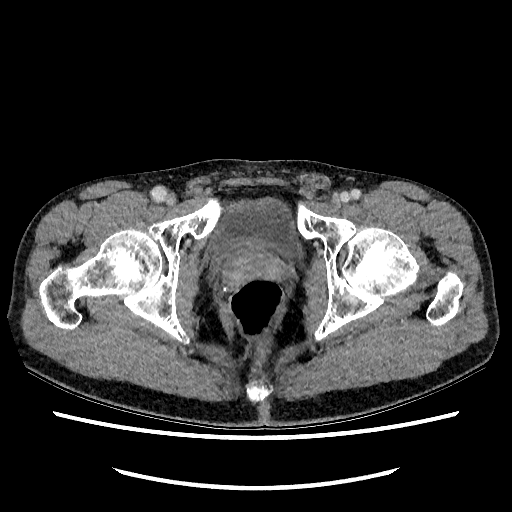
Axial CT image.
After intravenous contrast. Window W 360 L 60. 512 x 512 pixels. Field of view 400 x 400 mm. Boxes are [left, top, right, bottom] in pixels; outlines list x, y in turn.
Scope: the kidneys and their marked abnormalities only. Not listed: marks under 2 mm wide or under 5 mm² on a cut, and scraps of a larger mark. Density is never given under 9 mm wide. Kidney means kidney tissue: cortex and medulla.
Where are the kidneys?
This slice is roughly 20 cm below the level of the kidneys and shows no kidney.
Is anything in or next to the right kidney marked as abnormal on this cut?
No.
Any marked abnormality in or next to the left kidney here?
No.